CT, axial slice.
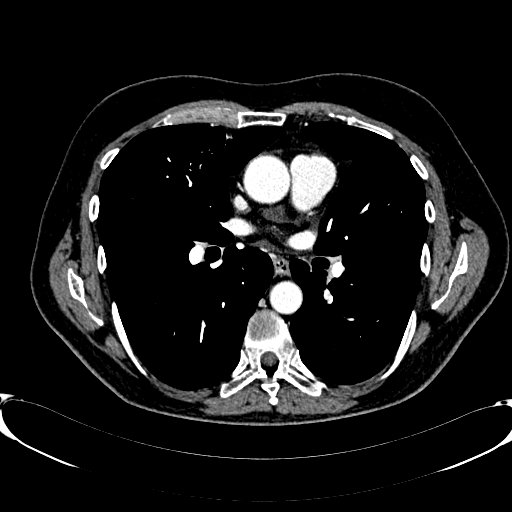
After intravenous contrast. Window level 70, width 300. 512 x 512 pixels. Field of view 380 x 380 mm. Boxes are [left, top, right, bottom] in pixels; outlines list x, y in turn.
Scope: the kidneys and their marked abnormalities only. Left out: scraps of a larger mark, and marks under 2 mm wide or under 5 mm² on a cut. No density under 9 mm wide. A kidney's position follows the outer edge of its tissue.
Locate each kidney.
This slice is roughly 17 cm above the level of the kidneys and shows no kidney.
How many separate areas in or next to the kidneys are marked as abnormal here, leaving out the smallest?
None.